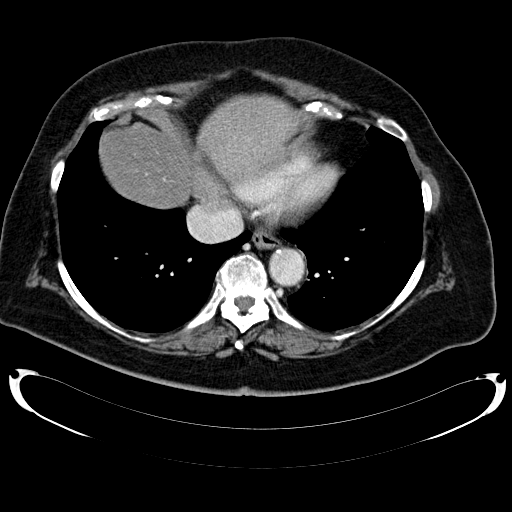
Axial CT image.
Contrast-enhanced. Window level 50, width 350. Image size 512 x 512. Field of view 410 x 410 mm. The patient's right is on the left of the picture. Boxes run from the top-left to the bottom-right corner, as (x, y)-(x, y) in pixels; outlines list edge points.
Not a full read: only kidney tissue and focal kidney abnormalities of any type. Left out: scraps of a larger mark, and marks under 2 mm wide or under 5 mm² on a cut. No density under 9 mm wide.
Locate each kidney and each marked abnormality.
This slice is about 11 cm above the level of the kidney and shows no kidney.